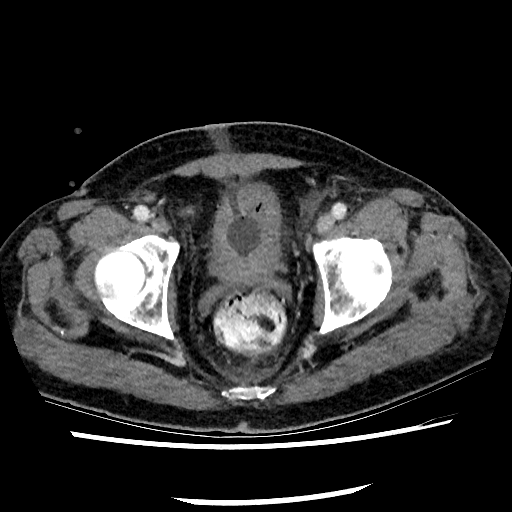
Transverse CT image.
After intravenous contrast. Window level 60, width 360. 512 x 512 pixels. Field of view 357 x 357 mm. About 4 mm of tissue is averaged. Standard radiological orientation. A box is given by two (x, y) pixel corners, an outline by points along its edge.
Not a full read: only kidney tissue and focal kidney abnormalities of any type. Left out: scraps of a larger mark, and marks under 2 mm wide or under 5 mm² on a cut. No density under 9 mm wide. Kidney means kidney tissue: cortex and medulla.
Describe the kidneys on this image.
The slice lies below the level of the kidneys, by roughly 10 cm; no kidney tissue is cut.